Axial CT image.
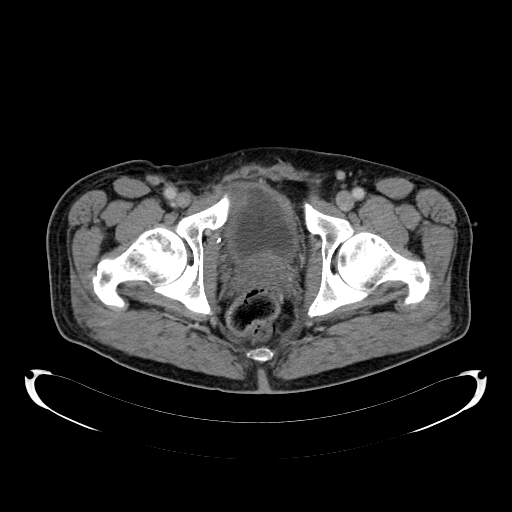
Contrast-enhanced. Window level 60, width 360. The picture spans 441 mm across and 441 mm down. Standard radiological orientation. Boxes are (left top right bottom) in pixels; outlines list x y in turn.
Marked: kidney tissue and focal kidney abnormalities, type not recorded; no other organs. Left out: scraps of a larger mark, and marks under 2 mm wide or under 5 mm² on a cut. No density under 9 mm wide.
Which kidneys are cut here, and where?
The slice lies below the level of the kidneys, by about 16 cm; no kidney tissue is cut.
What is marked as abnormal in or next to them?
None.